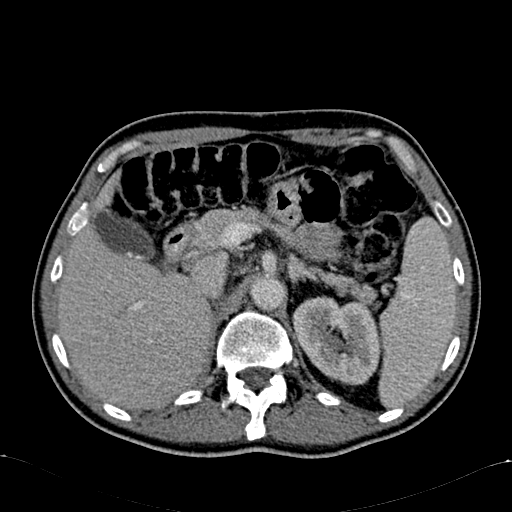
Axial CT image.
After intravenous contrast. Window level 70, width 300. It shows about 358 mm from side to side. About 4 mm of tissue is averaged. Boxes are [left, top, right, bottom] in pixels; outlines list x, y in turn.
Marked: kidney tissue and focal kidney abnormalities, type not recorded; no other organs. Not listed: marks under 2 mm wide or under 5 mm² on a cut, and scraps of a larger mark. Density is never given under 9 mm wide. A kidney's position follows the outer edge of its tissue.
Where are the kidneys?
No right kidney on this image. The left renal parenchyma is at [291, 295, 381, 387]; the slice crosses its upper pole.
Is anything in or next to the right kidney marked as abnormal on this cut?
No.
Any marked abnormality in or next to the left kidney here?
No. No focal abnormality is marked in the left kidney on this image.